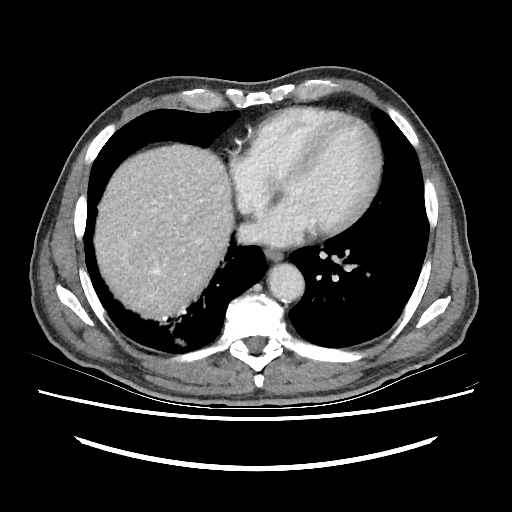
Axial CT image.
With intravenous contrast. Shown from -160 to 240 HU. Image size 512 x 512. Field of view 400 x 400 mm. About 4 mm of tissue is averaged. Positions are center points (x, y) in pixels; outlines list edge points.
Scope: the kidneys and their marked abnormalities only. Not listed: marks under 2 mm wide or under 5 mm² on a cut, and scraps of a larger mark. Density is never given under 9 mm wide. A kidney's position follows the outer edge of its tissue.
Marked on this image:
No kidney is on this slice, which lies roughly 8 cm above the level of the kidneys.